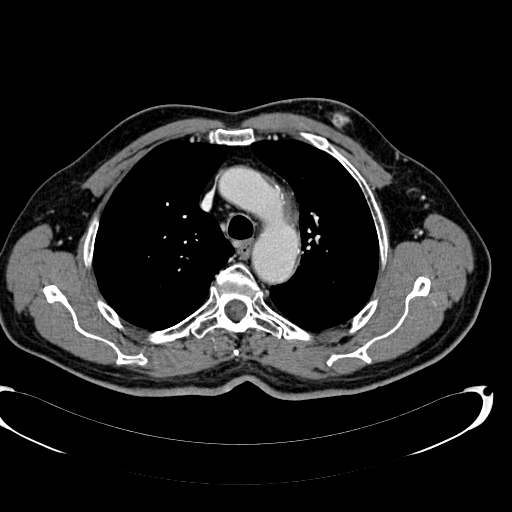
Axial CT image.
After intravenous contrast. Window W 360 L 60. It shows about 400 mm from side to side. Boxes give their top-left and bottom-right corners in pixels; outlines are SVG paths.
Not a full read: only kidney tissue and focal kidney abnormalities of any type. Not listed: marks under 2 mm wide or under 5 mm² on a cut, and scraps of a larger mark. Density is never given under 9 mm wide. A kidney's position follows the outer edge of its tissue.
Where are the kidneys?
No kidney is on this slice, which lies roughly 22 cm above the level of the kidney.
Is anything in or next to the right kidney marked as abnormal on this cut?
No.
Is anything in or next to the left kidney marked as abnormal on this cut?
No.